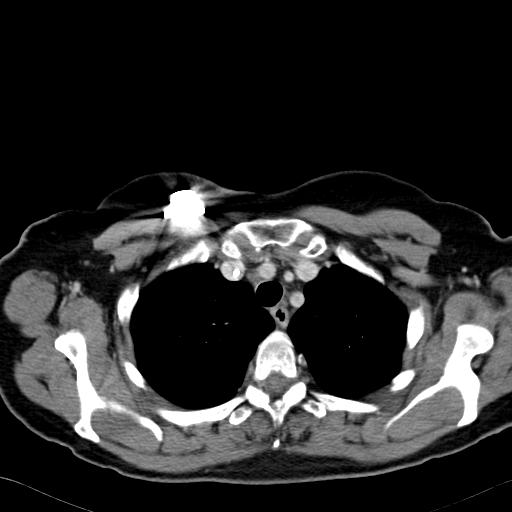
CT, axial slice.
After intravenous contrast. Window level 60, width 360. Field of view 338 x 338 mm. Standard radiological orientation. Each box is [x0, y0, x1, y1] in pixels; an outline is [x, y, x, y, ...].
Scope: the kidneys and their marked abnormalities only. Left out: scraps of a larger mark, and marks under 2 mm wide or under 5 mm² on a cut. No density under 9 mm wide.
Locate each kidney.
No kidney is on this slice, which lies roughly 19 cm above the level of the kidneys.
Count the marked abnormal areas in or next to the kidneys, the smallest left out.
None.